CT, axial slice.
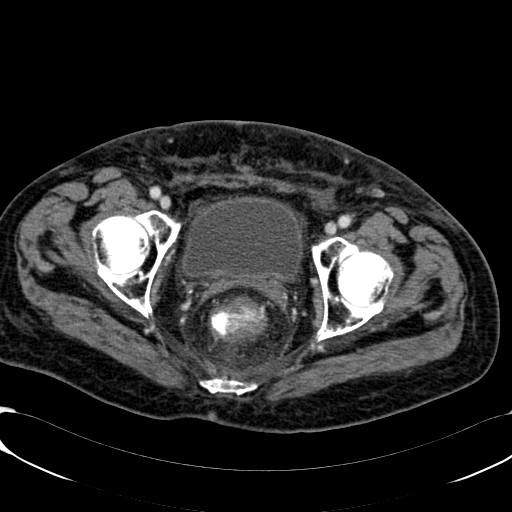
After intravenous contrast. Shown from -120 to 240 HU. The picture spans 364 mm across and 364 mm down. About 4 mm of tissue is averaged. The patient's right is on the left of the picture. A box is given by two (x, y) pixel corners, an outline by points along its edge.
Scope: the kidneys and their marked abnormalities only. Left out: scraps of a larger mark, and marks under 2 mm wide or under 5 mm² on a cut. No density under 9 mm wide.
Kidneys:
The slice lies below the level of the kidneys, by roughly 14 cm; no kidney tissue is cut.